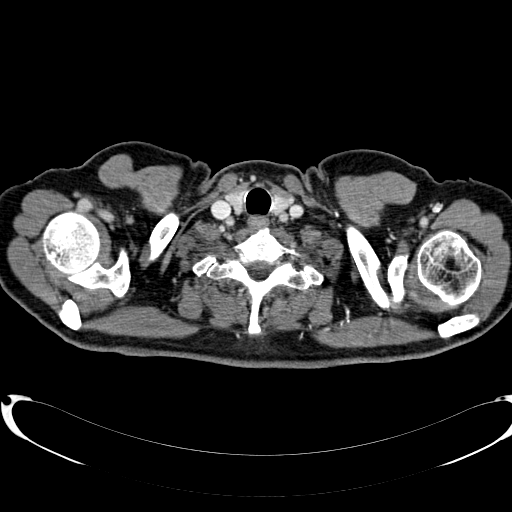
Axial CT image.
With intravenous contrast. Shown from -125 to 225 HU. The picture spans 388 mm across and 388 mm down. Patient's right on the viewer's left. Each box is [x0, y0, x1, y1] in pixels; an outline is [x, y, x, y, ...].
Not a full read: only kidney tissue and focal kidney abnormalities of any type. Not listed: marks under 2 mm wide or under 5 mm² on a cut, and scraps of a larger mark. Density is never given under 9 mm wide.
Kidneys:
No kidney is on this slice, which lies about 30 cm above the level of the kidneys.